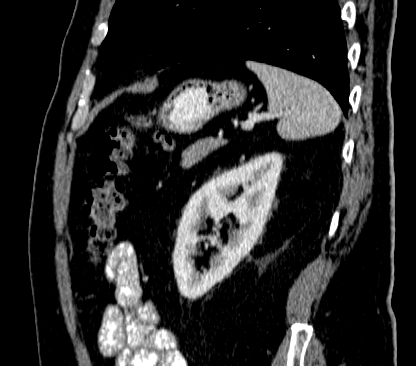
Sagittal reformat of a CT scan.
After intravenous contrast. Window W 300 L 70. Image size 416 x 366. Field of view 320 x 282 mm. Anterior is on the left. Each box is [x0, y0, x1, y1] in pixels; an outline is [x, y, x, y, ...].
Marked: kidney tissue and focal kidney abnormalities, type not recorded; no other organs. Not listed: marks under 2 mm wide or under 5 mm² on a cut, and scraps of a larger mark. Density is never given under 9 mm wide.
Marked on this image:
Left kidney [171, 150, 285, 300].
The left kidney shows no marked abnormality here.